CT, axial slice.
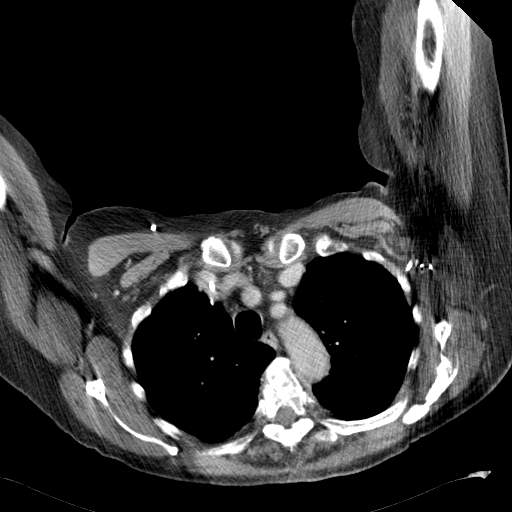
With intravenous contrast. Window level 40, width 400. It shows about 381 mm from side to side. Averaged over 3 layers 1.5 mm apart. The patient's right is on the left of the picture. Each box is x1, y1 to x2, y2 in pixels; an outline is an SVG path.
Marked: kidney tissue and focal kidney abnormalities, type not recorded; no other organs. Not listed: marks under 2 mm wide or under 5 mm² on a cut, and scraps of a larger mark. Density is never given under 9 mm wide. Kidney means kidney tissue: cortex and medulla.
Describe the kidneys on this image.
This slice is roughly 17 cm above the level of the kidneys and shows no kidney.